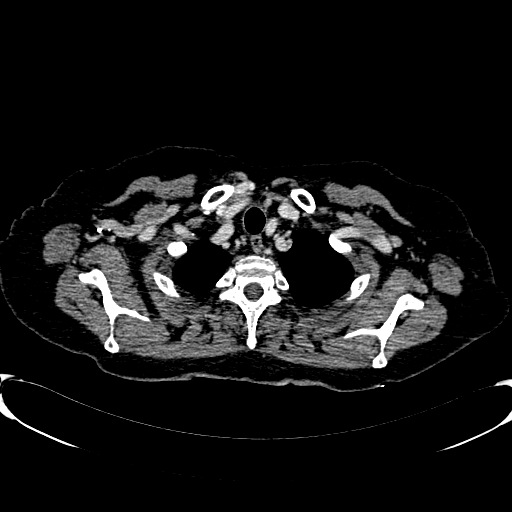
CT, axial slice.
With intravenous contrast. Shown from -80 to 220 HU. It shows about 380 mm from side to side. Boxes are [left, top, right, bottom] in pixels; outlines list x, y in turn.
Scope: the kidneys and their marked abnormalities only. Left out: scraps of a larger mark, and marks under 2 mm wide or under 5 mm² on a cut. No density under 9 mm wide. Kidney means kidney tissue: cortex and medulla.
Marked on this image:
No kidney is on this slice, which lies about 28 cm above the level of the kidney.